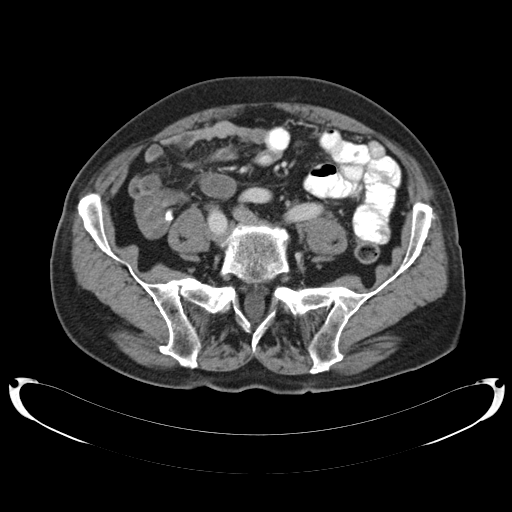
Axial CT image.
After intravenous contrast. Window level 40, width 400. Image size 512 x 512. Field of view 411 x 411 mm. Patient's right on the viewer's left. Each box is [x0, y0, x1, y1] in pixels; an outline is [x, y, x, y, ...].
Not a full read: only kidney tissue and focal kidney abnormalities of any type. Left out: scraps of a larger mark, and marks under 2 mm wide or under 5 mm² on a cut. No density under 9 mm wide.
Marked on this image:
No kidney is on this slice, which lies about 4 cm below the level of the kidneys.